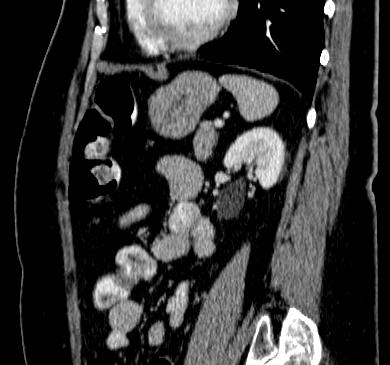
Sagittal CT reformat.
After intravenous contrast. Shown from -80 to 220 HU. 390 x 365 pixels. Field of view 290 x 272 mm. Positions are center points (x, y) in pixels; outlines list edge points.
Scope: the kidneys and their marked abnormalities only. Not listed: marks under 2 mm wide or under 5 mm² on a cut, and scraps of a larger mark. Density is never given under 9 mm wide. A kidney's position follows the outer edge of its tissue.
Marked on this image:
Left kidney tissue: outline (256, 127) (271, 127) (280, 137) (284, 145) (284, 159) (281, 166) (283, 171) (281, 175) (278, 177) (278, 181) (274, 182) (268, 189) (265, 189) (261, 185) (257, 177) (256, 170) (251, 163) (244, 163) (238, 167) (226, 167) (225, 165) (226, 154) (233, 143) (243, 133) (247, 133) (251, 129) (255, 129).